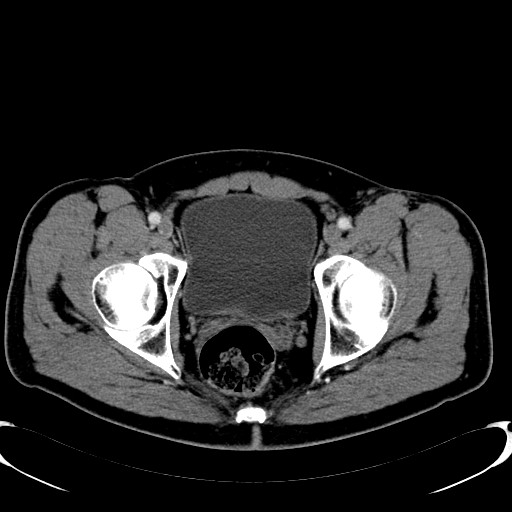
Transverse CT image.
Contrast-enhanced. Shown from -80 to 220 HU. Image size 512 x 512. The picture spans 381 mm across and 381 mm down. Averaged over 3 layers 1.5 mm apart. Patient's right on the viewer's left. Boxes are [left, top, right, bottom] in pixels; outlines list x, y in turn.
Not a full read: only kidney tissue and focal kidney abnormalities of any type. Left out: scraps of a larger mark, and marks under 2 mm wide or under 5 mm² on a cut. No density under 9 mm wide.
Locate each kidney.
This slice is roughly 19 cm below the level of the kidneys and shows no kidney.
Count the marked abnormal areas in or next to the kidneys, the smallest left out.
None.